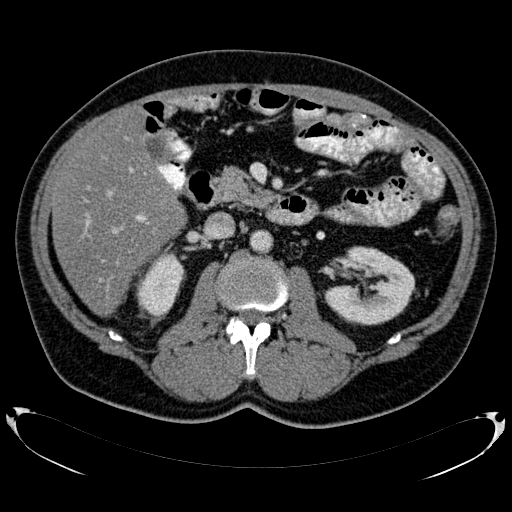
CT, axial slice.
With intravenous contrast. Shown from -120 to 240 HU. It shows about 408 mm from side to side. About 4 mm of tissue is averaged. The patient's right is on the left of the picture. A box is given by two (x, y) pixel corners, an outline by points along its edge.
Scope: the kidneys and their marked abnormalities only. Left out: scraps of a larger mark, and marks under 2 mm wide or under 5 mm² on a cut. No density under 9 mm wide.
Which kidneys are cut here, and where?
Right kidney tissue: (136, 253)-(185, 319), cut through its upper pole. Left kidney tissue: (325, 246)-(416, 326), at the level of its mid portion.
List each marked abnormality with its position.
No focal abnormality is marked in either kidney on this image.